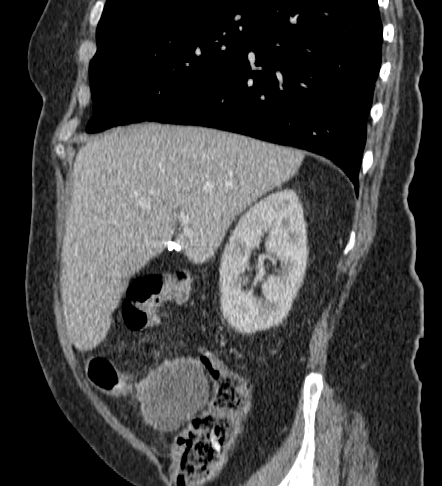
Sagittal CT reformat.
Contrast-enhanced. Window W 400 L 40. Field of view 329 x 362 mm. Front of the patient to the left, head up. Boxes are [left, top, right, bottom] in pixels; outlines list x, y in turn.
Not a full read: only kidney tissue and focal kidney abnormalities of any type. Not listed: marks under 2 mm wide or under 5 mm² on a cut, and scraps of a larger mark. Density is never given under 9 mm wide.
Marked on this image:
Right kidney [218, 187, 309, 335].
No focal abnormality is marked in the right kidney on this image.